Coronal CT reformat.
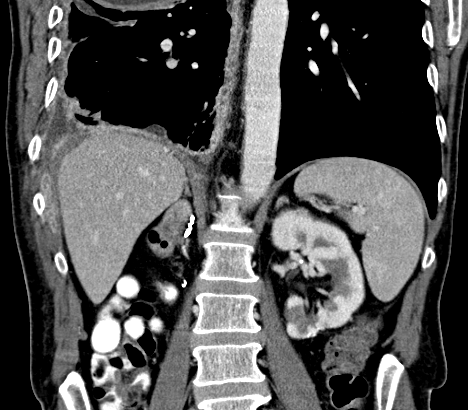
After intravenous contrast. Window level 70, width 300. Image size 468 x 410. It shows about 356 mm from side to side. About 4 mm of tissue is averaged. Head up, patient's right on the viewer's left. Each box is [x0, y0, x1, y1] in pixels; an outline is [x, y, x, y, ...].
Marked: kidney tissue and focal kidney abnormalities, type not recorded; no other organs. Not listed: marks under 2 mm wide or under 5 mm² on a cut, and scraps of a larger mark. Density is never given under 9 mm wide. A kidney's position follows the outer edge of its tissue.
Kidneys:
No right kidney on this image. Left kidney tissue: in two parts, outline [291, 211, 315, 221, 322, 221, 334, 225, 341, 230, 350, 242, 352, 249, 359, 261, 363, 274, 364, 298, 362, 303, 352, 314, 350, 320, 341, 327, 324, 329, 316, 335, 309, 338, 295, 338, 289, 335, 287, 331, 287, 322, 298, 323, 303, 321, 306, 315, 309, 316, 315, 313, 318, 309, 318, 305, 322, 305, 329, 298, 333, 283, 330, 275, 318, 275, 314, 264, 309, 262, 308, 258, 299, 249, 281, 251, 275, 246, 272, 239, 275, 220, 283, 213] and outline [292, 295, 297, 295, 304, 300, 304, 305, 306, 313, 304, 314, 299, 307, 286, 308, 286, 303].
- 17 by 13 mm abnormality of the left kidney, medial lower third, at [283, 306, 307, 324]; about 60 HU inside, hypodense to the adjacent parenchyma (100 HU).